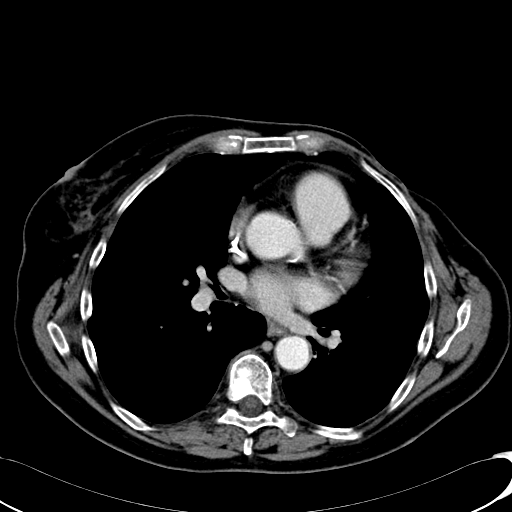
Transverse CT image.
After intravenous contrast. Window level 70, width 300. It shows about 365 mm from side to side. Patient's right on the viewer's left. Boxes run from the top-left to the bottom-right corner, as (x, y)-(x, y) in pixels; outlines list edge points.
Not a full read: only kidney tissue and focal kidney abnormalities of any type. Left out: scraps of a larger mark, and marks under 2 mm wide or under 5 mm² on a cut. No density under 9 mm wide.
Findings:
The slice lies above the level of the kidneys, by roughly 10 cm; no kidney tissue is cut.